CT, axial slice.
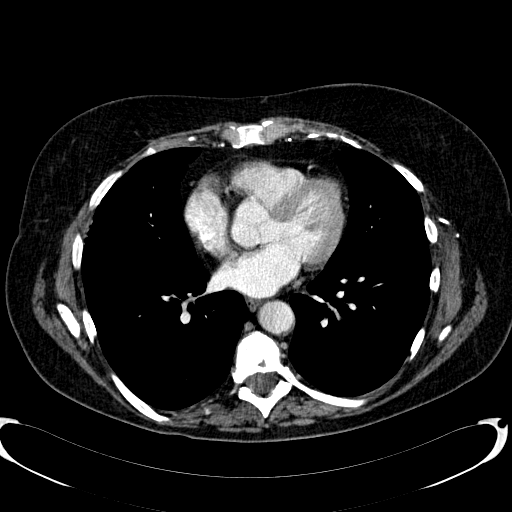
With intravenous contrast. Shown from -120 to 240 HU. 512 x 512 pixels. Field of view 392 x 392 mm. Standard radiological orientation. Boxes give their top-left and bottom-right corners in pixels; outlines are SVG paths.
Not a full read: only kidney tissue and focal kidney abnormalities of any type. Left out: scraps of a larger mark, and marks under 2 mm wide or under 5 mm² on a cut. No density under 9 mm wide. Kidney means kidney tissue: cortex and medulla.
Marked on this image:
The slice lies above the level of the kidneys, by about 12 cm; no kidney tissue is cut.